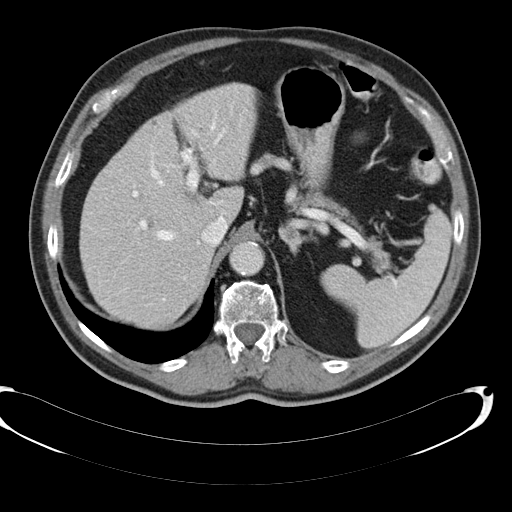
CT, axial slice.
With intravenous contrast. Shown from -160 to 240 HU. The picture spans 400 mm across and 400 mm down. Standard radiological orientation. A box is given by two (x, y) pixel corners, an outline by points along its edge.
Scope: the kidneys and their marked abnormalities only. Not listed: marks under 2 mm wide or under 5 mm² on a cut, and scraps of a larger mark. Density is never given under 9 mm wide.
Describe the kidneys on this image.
No kidney is on this slice, which lies less than 3 cm above the level of the kidney.